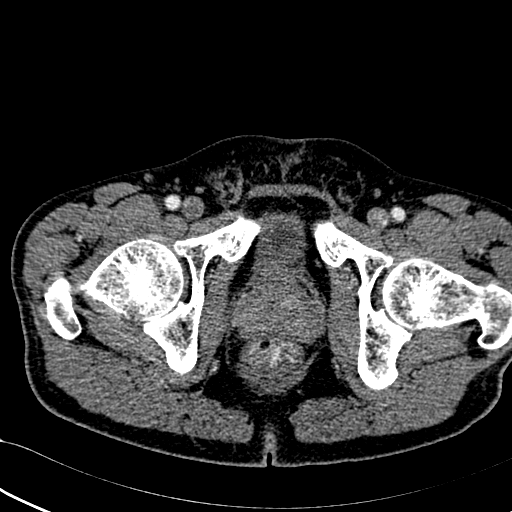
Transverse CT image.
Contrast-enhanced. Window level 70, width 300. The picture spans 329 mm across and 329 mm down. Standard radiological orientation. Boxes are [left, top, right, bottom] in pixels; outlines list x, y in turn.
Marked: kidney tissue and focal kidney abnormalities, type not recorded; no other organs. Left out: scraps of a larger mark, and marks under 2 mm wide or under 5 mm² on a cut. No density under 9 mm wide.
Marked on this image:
No kidney is on this slice, which lies about 19 cm below the level of the kidney.